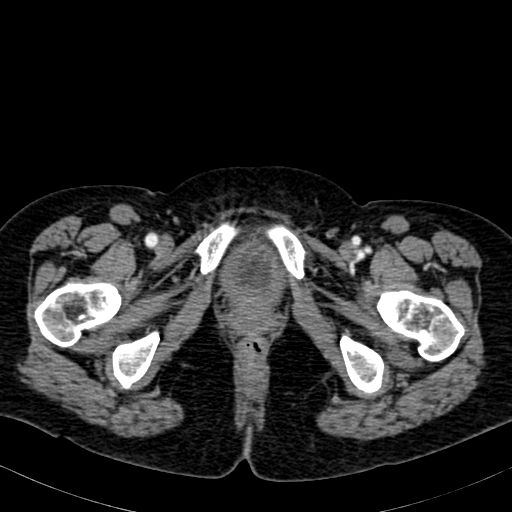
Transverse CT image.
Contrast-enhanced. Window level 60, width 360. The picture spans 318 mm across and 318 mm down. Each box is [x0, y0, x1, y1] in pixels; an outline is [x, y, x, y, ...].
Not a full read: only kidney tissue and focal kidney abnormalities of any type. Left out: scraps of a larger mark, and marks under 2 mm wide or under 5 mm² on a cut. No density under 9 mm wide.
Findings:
No kidney is on this slice, which lies roughly 21 cm below the level of the kidneys.